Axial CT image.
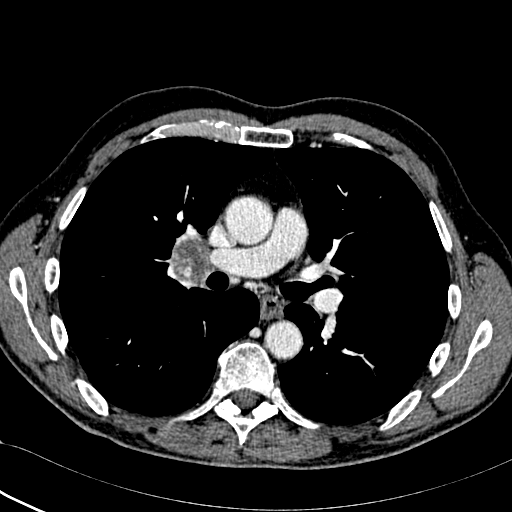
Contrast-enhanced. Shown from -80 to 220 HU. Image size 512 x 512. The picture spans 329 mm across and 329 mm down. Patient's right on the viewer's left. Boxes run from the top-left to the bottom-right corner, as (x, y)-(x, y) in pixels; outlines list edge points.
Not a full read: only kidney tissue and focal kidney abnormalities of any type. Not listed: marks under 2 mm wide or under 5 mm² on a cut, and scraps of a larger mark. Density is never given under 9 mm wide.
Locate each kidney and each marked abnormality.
This slice is about 15 cm above the level of the kidney and shows no kidney.